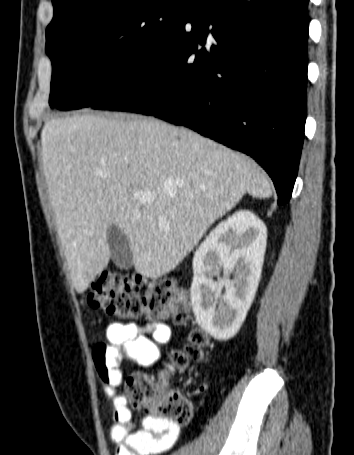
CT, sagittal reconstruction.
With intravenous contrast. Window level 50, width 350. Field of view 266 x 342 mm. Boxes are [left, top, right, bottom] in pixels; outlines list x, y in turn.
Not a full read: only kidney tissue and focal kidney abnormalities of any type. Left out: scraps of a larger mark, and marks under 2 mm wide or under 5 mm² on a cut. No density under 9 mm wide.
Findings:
Right kidney [189, 209, 269, 343].
The right kidney shows no marked lesion here.